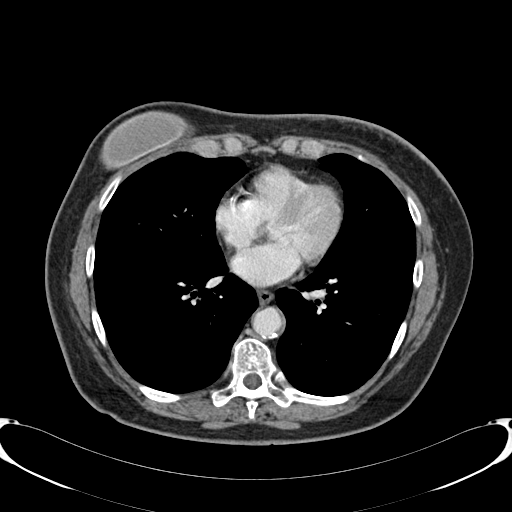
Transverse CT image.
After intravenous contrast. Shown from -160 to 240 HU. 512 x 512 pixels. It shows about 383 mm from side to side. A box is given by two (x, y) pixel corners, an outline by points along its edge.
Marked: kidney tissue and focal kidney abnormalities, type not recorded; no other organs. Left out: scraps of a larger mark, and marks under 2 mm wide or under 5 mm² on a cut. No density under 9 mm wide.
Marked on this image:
This slice is about 10 cm above the level of the kidneys and shows no kidney.